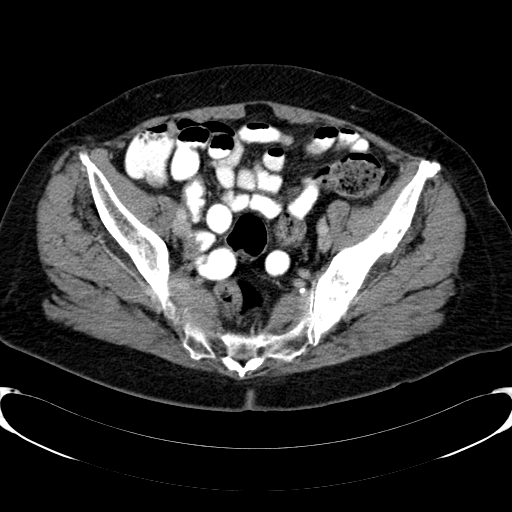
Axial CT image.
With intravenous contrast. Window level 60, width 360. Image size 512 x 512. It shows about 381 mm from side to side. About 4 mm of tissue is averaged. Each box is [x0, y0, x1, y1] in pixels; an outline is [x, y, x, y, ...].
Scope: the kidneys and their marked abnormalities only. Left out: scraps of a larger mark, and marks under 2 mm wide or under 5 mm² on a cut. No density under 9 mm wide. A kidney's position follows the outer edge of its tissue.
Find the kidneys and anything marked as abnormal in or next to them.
This slice is about 8 cm below the level of the kidneys and shows no kidney.